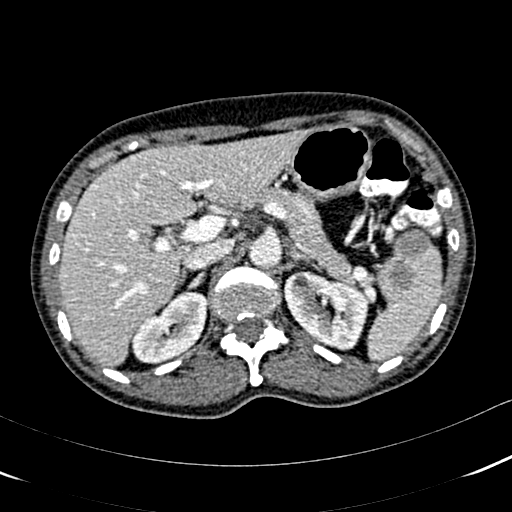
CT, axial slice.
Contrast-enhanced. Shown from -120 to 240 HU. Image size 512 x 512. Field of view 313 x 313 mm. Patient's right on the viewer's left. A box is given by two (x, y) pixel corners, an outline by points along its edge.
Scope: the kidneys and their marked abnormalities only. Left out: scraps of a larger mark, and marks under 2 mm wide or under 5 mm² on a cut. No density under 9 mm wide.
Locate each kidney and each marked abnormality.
Right kidney (132, 290)-(209, 366), at the level of its upper third. Left kidney tissue: outline (303, 272) (310, 272) (314, 273) (315, 275) (322, 276) (323, 278) (326, 278) (328, 281) (339, 281) (340, 283) (344, 283) (345, 285) (355, 285) (359, 290) (365, 294) (366, 298) (370, 301) (370, 309) (368, 310) (368, 316) (366, 317) (365, 326) (363, 327) (362, 334) (360, 335) (360, 339) (358, 340) (357, 344) (354, 345) (351, 350) (340, 350) (334, 347) (333, 345) (324, 344) (321, 340) (317, 339) (315, 335) (312, 335) (307, 329) (304, 329) (296, 321) (296, 318) (294, 317) (293, 313) (291, 312) (287, 304) (286, 297) (284, 295) (284, 289) (286, 280) (291, 275) (295, 275) (292, 282) (292, 283) (295, 286) (306, 288) (309, 284) (309, 281), cut through its upper third.
The left kidney has an abnormality of 1.0 x 0.8 cm, anteromedial part, at (291, 273)-(310, 289).
The right kidney shows no marked abnormality here.